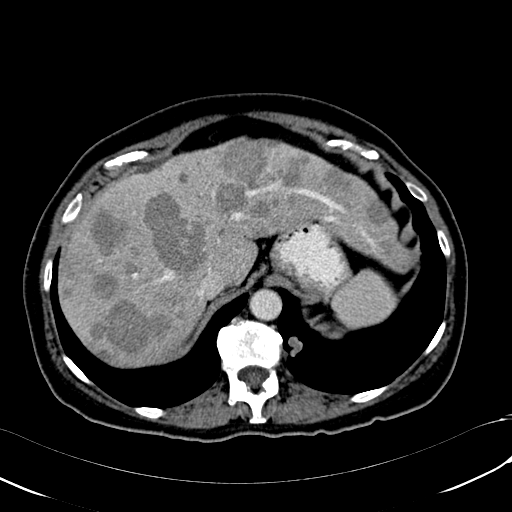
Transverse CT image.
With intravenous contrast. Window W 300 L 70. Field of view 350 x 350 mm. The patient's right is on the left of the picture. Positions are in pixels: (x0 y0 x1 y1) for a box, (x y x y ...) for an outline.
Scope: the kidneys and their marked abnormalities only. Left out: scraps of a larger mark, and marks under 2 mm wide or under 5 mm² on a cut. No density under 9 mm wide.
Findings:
This slice is about 3 cm above the level of the kidneys and shows no kidney.